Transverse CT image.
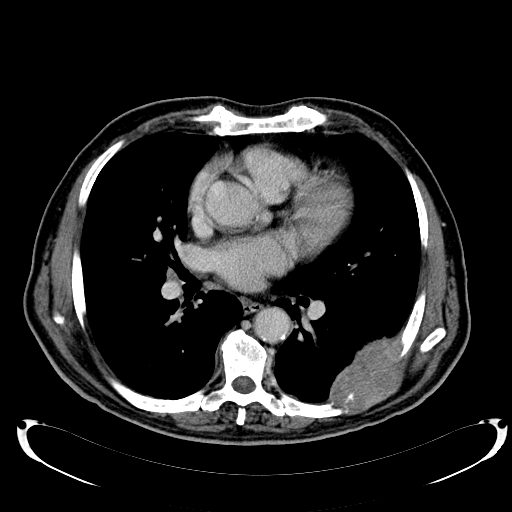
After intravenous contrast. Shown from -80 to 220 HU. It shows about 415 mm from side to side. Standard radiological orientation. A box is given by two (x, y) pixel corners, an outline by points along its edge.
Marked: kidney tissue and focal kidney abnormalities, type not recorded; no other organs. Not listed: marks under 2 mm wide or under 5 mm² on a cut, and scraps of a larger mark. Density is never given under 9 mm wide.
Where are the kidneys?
This slice is roughly 16 cm above the level of the kidneys and shows no kidney.
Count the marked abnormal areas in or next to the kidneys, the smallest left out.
None.